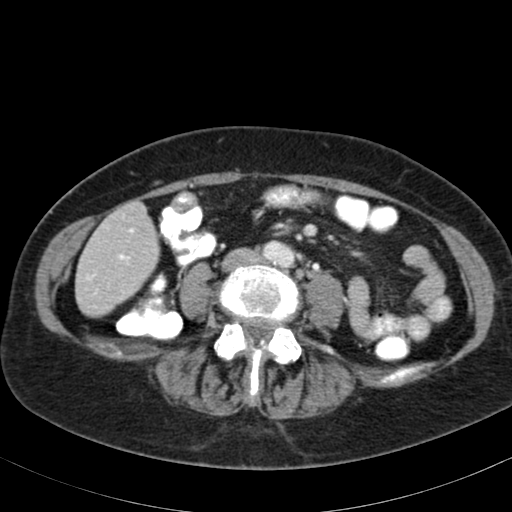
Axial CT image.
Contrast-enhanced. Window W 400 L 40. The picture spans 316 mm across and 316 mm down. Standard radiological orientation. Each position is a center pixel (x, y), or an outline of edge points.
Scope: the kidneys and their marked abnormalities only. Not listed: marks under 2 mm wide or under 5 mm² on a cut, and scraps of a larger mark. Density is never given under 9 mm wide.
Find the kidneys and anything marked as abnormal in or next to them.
The slice lies below the level of the kidneys, by about 3 cm; no kidney tissue is cut.